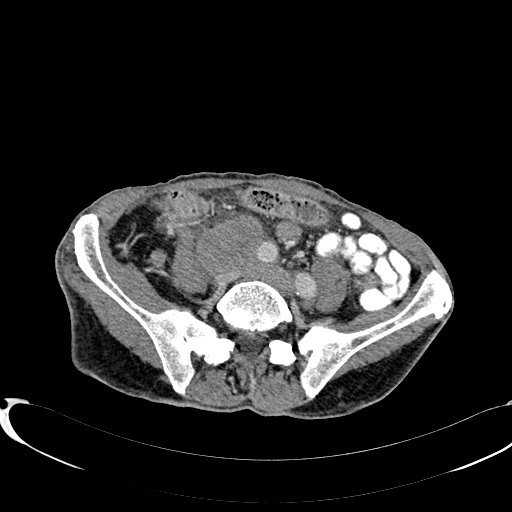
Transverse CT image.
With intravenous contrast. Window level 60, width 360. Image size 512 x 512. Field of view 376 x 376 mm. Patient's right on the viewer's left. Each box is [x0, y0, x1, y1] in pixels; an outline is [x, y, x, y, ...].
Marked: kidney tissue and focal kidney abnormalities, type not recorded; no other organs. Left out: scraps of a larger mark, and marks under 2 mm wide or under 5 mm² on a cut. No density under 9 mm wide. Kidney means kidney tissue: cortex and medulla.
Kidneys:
This slice is about 7 cm below the level of the kidneys and shows no kidney.